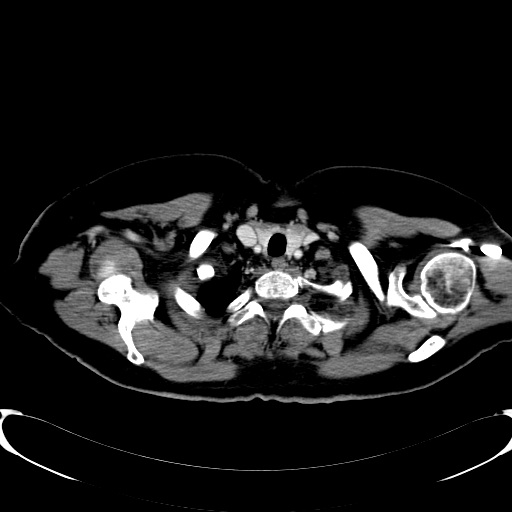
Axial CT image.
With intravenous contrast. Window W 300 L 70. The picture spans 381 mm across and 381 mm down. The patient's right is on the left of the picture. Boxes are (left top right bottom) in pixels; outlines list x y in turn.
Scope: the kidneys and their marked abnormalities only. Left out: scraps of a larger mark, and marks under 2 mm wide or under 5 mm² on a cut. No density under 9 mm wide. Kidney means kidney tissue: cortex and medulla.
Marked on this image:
The slice lies above the level of the kidneys, by about 28 cm; no kidney tissue is cut.